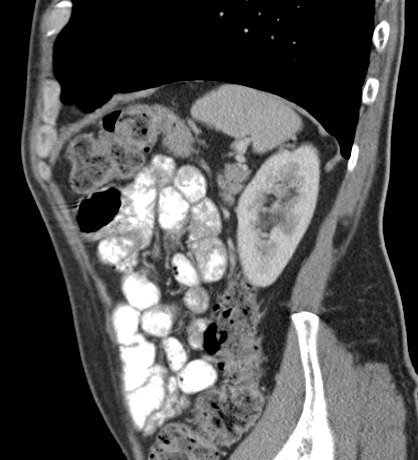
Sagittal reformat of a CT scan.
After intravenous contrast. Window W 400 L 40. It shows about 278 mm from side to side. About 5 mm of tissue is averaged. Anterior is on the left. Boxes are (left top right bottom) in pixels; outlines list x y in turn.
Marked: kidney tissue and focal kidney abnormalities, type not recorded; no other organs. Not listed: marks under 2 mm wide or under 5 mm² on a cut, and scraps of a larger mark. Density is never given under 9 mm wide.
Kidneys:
Left kidney tissue: outline (301 146 313 147 317 152 319 160 319 188 312 216 293 255 277 279 267 287 257 287 254 286 245 276 239 256 237 238 238 205 250 181 256 175 262 165 272 155 281 151 290 151).